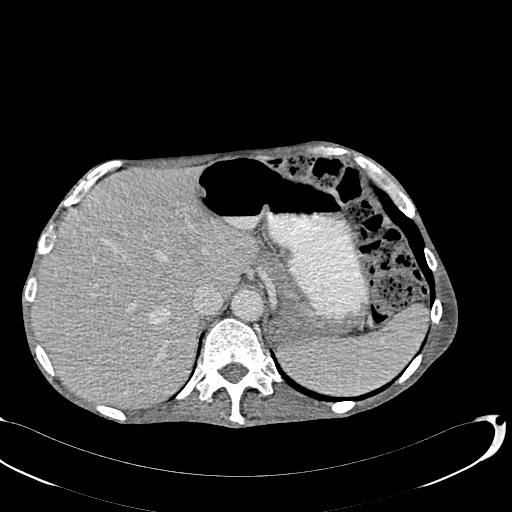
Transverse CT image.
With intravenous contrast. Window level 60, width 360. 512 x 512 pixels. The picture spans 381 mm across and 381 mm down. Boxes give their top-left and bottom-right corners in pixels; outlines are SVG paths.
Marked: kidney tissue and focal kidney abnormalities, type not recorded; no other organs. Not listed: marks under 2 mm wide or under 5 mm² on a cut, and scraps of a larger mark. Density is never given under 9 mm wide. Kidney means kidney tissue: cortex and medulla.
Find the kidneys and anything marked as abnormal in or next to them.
The slice lies above the level of the kidney, by about 6 cm; no kidney tissue is cut.